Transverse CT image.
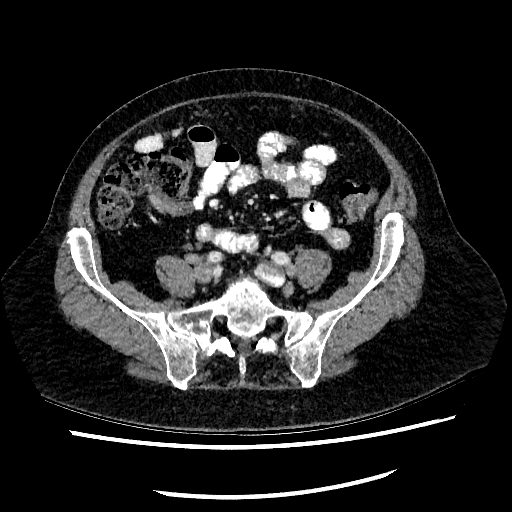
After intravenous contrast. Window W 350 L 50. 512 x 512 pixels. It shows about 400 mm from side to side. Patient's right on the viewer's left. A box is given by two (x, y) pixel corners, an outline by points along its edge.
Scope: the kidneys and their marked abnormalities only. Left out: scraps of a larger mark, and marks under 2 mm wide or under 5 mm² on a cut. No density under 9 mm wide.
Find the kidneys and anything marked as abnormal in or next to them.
This slice is roughly 3 cm below the level of the kidneys and shows no kidney.